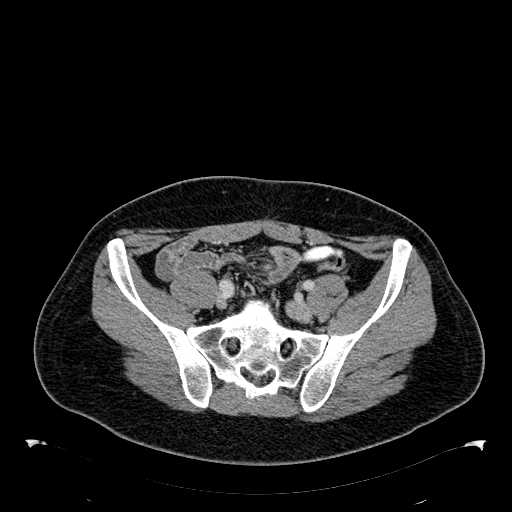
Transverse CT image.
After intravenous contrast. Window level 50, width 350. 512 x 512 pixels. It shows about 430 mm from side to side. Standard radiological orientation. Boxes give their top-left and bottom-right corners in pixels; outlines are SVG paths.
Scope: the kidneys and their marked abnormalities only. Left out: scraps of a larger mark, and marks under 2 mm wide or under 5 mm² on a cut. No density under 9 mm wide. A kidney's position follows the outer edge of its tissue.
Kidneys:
The slice lies below the level of the kidneys, by roughly 11 cm; no kidney tissue is cut.